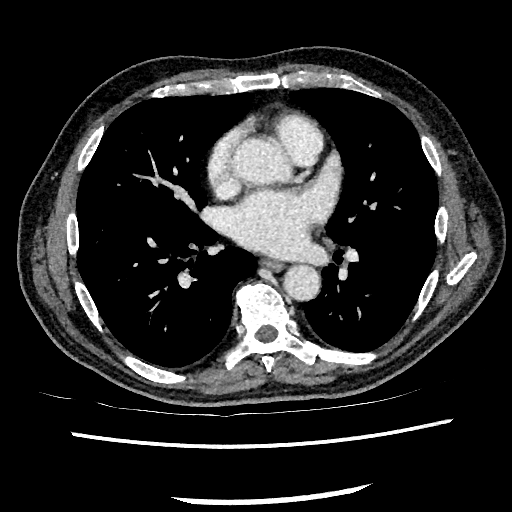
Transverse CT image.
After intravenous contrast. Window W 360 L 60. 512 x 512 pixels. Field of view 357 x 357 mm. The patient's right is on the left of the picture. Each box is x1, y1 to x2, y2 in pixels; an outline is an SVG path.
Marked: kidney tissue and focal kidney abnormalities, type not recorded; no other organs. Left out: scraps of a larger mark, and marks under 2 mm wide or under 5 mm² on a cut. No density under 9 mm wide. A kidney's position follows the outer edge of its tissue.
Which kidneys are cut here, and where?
The slice lies above the level of the kidneys, by roughly 11 cm; no kidney tissue is cut.
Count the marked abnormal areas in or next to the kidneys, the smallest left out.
None.